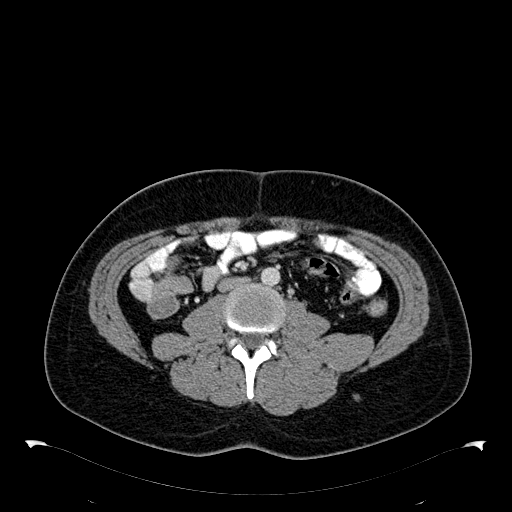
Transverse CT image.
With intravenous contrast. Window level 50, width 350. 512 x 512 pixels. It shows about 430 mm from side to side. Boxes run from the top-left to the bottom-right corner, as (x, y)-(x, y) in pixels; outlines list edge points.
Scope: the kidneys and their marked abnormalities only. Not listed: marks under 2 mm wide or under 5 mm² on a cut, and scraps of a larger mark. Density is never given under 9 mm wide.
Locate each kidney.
No kidney is on this slice, which lies less than 3 cm below the level of the kidneys.
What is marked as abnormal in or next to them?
None.